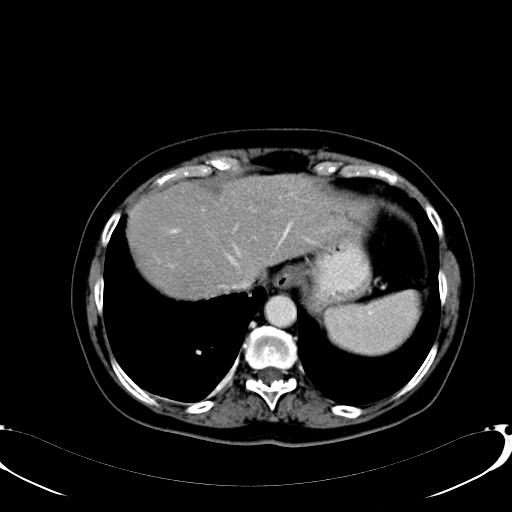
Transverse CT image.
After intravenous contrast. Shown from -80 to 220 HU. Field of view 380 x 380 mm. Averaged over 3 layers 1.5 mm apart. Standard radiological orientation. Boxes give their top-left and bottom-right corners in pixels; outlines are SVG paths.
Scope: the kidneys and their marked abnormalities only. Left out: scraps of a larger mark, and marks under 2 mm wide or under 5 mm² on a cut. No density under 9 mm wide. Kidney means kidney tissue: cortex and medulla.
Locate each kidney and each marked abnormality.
No kidney is on this slice, which lies roughly 4 cm above the level of the kidneys.